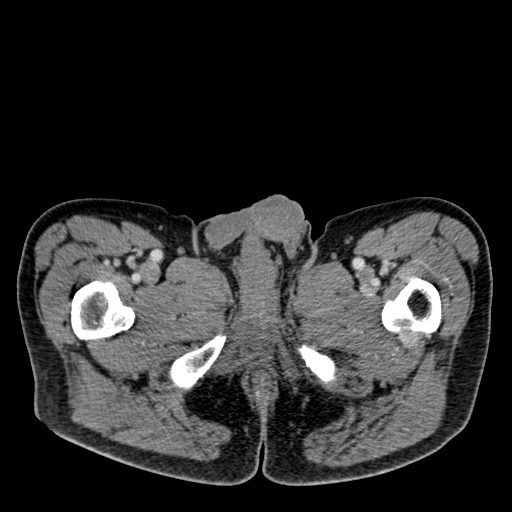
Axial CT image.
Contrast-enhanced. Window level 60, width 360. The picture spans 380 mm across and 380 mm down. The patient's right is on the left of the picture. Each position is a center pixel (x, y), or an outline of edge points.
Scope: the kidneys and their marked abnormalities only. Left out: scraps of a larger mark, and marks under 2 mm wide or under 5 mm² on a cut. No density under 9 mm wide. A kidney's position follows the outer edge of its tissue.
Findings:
The slice lies below the level of the kidney, by about 23 cm; no kidney tissue is cut.